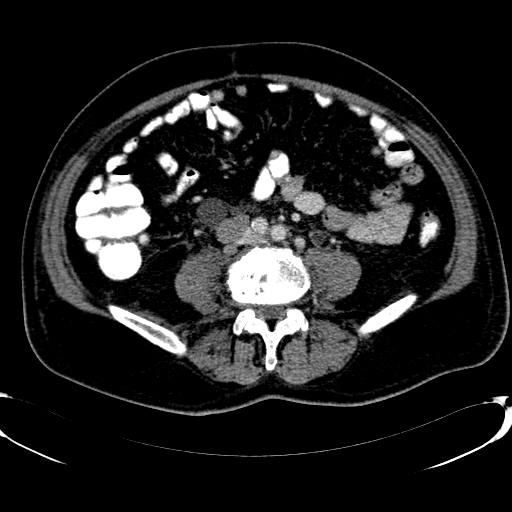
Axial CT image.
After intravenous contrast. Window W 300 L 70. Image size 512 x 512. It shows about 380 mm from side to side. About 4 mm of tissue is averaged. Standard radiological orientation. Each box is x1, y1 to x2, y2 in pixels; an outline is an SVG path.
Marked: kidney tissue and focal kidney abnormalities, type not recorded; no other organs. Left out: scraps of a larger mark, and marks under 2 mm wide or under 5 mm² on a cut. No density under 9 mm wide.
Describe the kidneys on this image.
This slice is roughly 3 cm below the level of the kidneys and shows no kidney.